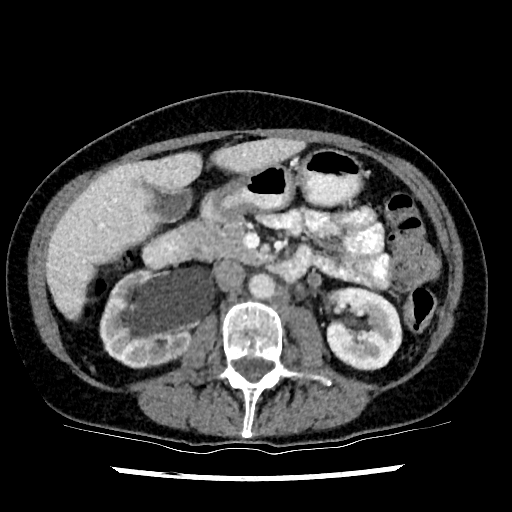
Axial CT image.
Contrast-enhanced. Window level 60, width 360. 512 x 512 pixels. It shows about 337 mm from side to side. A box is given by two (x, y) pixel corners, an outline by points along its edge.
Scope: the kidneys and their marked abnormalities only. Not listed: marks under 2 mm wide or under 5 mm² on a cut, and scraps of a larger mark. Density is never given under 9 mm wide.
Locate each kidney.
The right renal parenchyma is at (98, 268)-(193, 370), cut through its middle third. Left kidney (325, 287)-(405, 373).
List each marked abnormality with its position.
No focal lesion is recorded in either kidney on this cut.